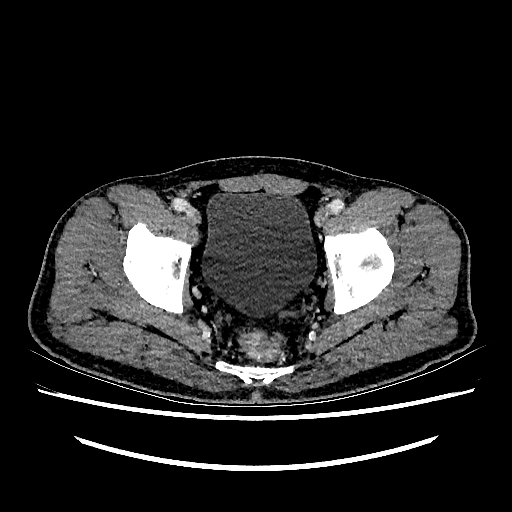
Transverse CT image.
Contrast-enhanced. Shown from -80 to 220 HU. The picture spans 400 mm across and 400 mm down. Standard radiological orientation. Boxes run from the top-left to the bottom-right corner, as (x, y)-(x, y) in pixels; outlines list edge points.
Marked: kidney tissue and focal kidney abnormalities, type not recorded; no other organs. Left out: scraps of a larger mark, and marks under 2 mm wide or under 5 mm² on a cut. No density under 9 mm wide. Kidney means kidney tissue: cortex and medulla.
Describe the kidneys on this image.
This slice is roughly 15 cm below the level of the kidneys and shows no kidney.